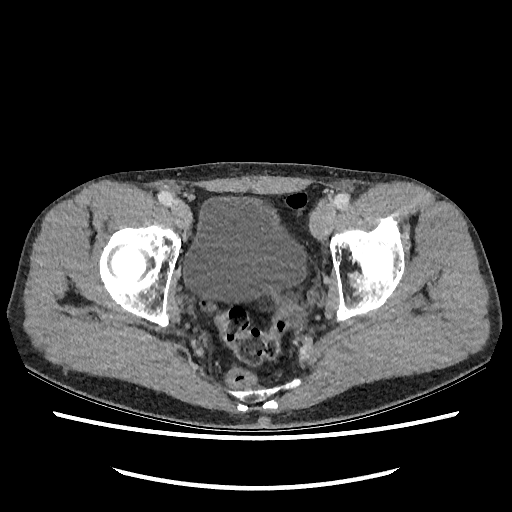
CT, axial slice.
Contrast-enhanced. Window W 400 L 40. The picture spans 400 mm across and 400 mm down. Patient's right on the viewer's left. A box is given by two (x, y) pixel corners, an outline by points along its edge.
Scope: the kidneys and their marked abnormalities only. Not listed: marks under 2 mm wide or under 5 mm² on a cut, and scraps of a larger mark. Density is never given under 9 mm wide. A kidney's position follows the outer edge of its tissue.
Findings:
The slice lies below the level of the kidneys, by roughly 17 cm; no kidney tissue is cut.